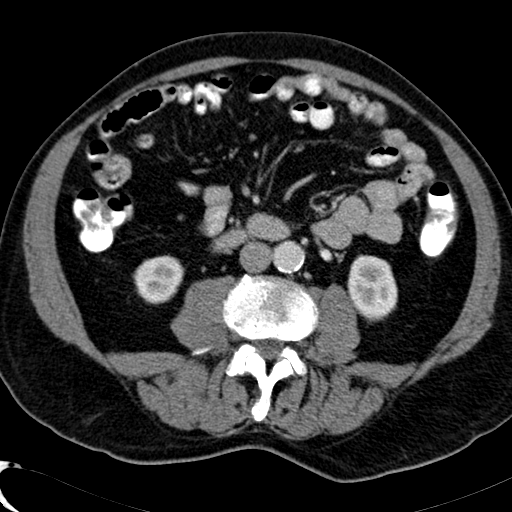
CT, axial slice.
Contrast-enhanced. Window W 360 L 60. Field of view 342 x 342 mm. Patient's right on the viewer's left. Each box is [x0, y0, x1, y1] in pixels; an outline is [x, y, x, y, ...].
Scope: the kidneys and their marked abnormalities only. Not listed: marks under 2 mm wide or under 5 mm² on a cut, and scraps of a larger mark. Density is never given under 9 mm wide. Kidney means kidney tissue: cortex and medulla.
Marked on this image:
Right kidney tissue: [133, 254, 186, 306]; the slice crosses its lower pole. The left renal parenchyma is at [345, 253, 400, 322]; the slice crosses its lower pole.
No focal abnormality is marked in either kidney on this image.